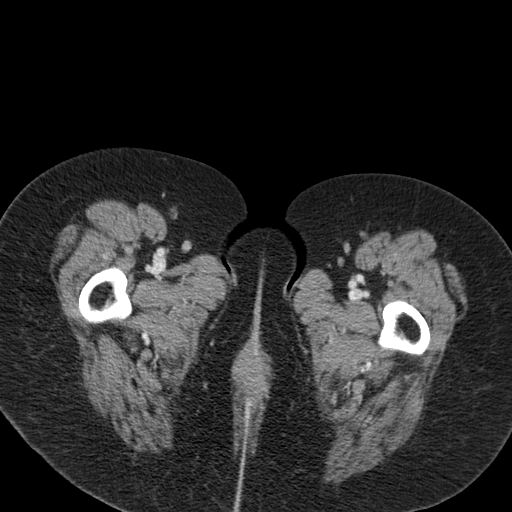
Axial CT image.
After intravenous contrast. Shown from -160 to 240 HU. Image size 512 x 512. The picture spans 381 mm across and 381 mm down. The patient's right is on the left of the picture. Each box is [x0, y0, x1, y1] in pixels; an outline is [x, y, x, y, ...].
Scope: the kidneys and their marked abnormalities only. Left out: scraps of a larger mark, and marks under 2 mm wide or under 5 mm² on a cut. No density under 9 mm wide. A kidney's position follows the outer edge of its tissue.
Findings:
The slice lies below the level of the kidneys, by about 22 cm; no kidney tissue is cut.